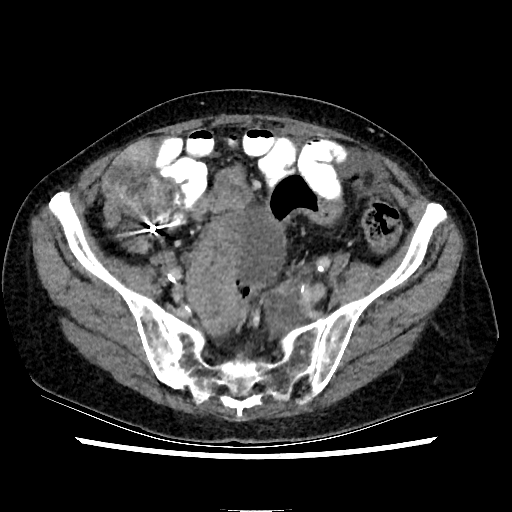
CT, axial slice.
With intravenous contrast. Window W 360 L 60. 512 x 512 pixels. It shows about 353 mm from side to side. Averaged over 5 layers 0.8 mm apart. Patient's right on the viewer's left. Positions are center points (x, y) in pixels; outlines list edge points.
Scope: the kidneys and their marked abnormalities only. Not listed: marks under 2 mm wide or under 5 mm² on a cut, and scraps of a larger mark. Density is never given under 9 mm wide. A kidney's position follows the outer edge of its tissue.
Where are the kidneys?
The slice lies below the level of the kidneys, by roughly 8 cm; no kidney tissue is cut.
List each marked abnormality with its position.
None.